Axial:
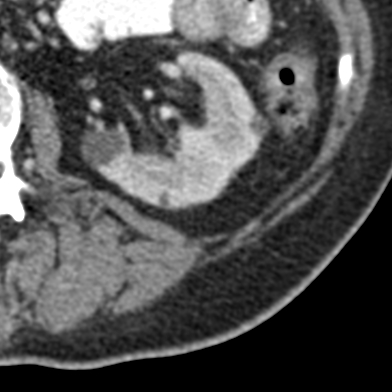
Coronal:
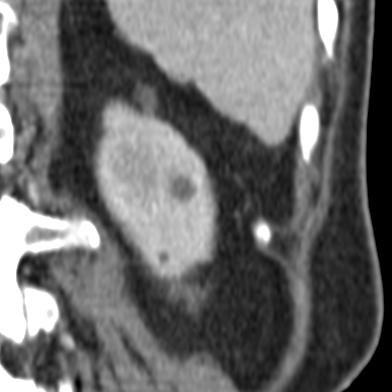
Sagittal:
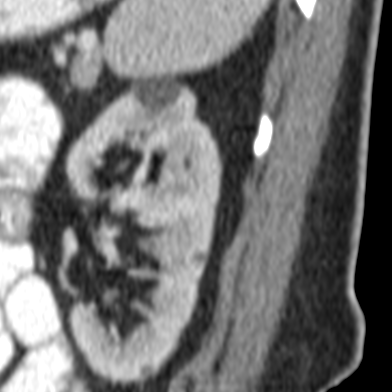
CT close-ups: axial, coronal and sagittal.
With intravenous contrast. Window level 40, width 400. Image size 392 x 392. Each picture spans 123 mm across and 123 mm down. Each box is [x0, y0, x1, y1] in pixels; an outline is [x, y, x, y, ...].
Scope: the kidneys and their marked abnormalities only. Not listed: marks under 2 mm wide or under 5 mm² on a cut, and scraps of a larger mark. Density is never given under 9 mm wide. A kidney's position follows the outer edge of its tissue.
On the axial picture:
Left kidney tissue: outline [188, 53, 203, 55, 225, 66, 241, 82, 245, 92, 251, 98, 255, 109, 250, 125, 254, 132, 260, 135, 261, 140, 258, 143, 258, 151, 230, 179, 228, 186, 217, 197, 193, 206, 168, 206, 168, 197, 163, 193, 159, 197, 159, 204, 152, 204, 118, 188, 99, 169, 102, 165, 108, 165, 121, 154, 125, 150, 126, 144, 131, 144, 137, 152, 143, 152, 145, 154, 166, 154, 173, 152, 182, 143, 183, 133, 190, 126, 199, 126, 202, 123, 200, 89, 183, 74, 178, 64, 179, 58]; the slice crosses its mid portion.
- Focal abnormality of the left kidney, medial part, 1.4 x 1.3 cm, outline [101, 129, 109, 131, 118, 131, 125, 142, 125, 151, 109, 165, 103, 165, 99, 169, 93, 169, 82, 158, 80, 154, 80, 139, 84, 131, 97, 131]; about 10 HU inside, near water density.
- Left renal focal abnormality, at [157, 191, 170, 210]; under 5 mm on this cut.
- The left kidney has a focal abnormality of 0.8 x 0.6 cm, lateral part, outline [257, 111, 269, 121, 269, 132, 266, 137, 261, 137, 254, 133, 250, 126, 254, 117, 254, 114].
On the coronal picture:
Left kidney [93, 98, 220, 284].
- Focal abnormality of the left kidney, at [157, 249, 170, 266]; under 5 mm on this cut.
- The left kidney has a focal abnormality of 0.8 x 0.7 cm, lateral mid portion, outline [178, 177, 183, 177, 188, 179, 192, 184, 194, 190, 193, 196, 186, 202, 181, 202, 177, 200, 170, 193, 170, 181, 172, 179].
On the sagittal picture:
Left kidney tissue: outline [182, 87, 187, 87, 193, 97, 196, 105, 197, 119, 215, 142, 221, 161, 221, 181, 208, 249, 205, 252, 199, 252, 195, 256, 195, 259, 203, 267, 197, 287, 196, 299, 186, 325, 171, 354, 157, 370, 150, 371, 147, 369, 143, 374, 143, 378, 137, 383, 114, 384, 96, 374, 87, 364, 72, 333, 71, 314, 79, 300, 87, 300, 97, 309, 107, 323, 115, 327, 123, 335, 131, 328, 136, 327, 142, 320, 152, 296, 158, 267, 152, 254, 152, 235, 147, 227, 132, 215, 132, 206, 139, 187, 149, 187, 158, 180, 163, 166, 163, 158, 159, 151, 146, 149, 139, 140, 117, 141, 104, 153, 101, 164, 93, 172, 92, 182, 81, 192, 75, 190, 69, 181, 67, 174, 68, 165, 71, 155, 77, 146, 77, 142, 83, 138, 85, 133, 102, 116, 108, 107, 121, 96, 126, 93, 136, 94, 141, 105, 147, 111, 154, 114, 164, 111, 171, 106].
- The left kidney has a focal abnormality of 1.6 x 1.2 cm, upper pole, outline [158, 76, 178, 78, 181, 80, 182, 90, 171, 107, 166, 111, 151, 114, 141, 106, 136, 96, 130, 91, 131, 82, 134, 78, 151, 78].
- Focal abnormality of the left kidney, at [140, 365, 153, 380]; under 5 mm on this cut.
- Focal abnormality of the left kidney, at [192, 249, 210, 267]; under 5 mm on this cut.
Axial [157, 191, 170, 210], coronal [157, 249, 170, 266] and sagittal [192, 249, 210, 267] show the same focal abnormality: left kidney, posteromedial mid portion, under 5 mm on the axial cut.